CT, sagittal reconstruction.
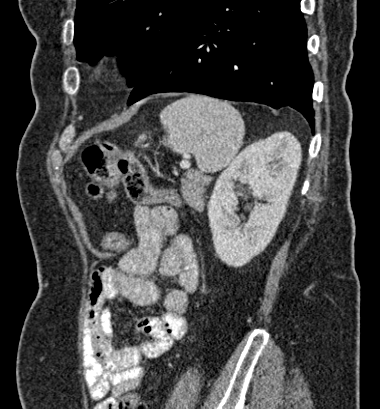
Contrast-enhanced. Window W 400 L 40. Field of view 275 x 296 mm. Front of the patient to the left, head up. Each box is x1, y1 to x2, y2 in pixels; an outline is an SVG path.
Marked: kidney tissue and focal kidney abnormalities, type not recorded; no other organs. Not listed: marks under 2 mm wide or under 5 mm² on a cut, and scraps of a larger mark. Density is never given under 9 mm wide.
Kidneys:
Left kidney tissue: outline M279 131H286L295 136L298 139L299 147L303 153L302 162L298 170V176L296 178L291 198L289 200V206L282 217L274 237L268 244L266 249L247 265L232 267L221 261L217 257L215 252V247L209 226L208 215V204L213 189L217 178L247 146L272 136Z.
No focal abnormality is recorded in the left kidney on this cut.